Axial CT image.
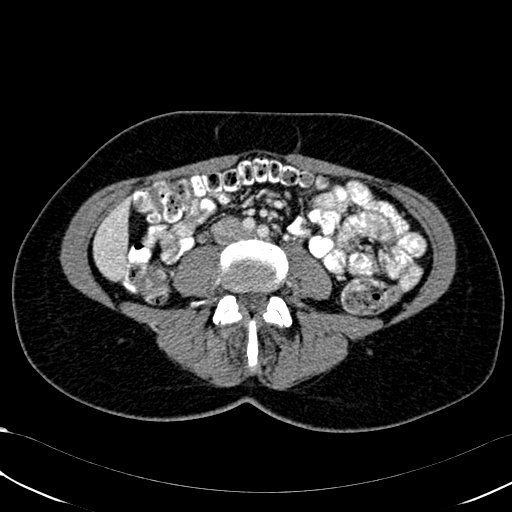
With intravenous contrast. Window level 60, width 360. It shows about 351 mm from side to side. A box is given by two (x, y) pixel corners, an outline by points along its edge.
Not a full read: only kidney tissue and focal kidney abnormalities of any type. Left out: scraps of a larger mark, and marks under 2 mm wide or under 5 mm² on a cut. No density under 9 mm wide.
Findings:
No kidney is on this slice, which lies less than 3 cm below the level of the kidneys.